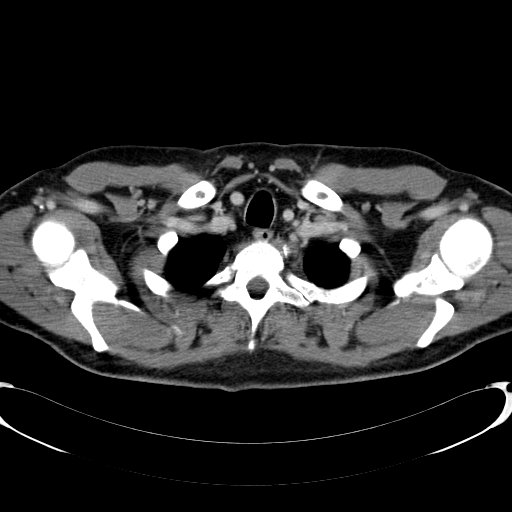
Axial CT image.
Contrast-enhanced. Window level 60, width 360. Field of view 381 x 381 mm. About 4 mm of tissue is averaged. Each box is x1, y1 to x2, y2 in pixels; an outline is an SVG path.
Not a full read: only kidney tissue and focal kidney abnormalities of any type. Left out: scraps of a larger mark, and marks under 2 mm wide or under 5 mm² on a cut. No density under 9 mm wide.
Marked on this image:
The slice lies above the level of the kidneys, by roughly 23 cm; no kidney tissue is cut.